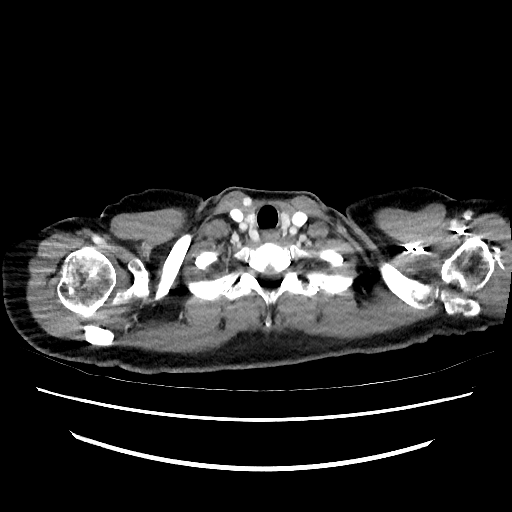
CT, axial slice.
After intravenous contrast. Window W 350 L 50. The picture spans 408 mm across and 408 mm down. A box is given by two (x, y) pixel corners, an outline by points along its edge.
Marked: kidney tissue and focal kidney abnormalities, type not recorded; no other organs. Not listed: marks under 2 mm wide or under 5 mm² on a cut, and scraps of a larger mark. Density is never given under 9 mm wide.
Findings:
No kidney is on this slice, which lies roughly 27 cm above the level of the kidneys.